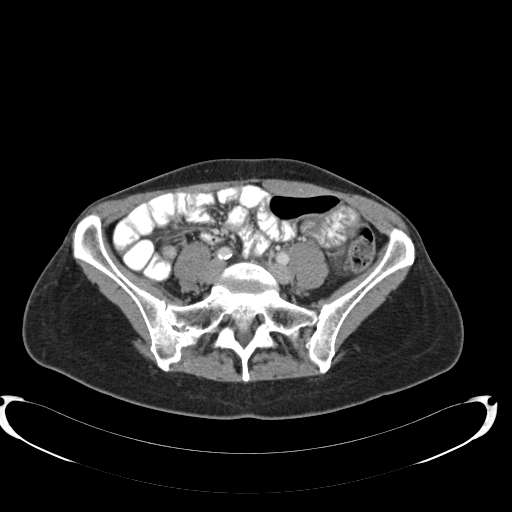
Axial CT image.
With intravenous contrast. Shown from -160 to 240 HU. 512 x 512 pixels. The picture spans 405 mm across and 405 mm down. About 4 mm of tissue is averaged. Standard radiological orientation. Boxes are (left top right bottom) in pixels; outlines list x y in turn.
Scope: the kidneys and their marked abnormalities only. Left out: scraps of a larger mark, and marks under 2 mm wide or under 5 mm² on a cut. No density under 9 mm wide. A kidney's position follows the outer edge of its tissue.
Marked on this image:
This slice is about 6 cm below the level of the kidney and shows no kidney.